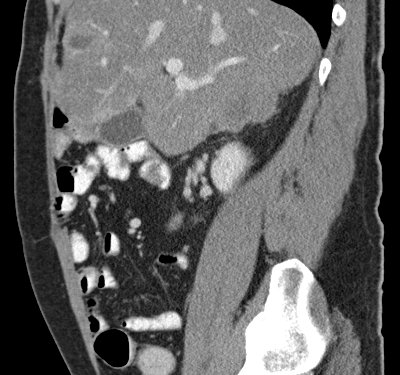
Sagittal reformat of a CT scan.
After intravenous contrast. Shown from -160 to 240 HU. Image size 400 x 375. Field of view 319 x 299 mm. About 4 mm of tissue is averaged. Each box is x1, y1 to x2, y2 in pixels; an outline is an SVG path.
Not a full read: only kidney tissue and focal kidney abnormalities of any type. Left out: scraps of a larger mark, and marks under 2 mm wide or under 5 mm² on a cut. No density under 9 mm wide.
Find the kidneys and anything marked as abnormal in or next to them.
Right kidney tissue: outline M229 144L239 145L245 152L248 163L238 181L228 192L224 193L220 191L216 186L211 175V167L215 158L218 156V153Z.
The right kidney shows no marked lesion here.